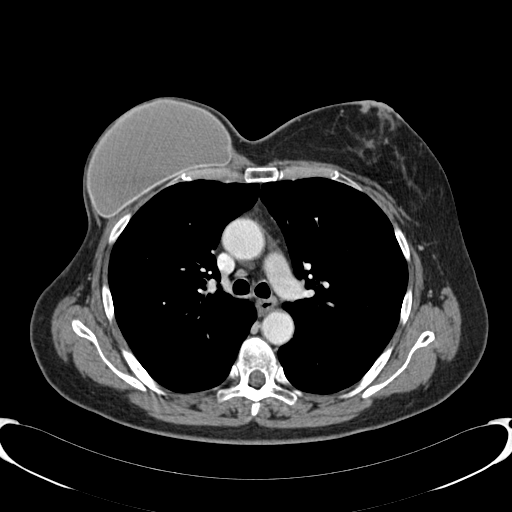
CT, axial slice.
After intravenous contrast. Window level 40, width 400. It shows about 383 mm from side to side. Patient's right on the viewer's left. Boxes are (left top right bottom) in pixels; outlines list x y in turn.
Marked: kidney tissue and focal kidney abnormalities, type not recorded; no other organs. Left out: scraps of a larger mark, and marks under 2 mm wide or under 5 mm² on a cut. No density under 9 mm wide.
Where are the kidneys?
No kidney is on this slice, which lies roughly 17 cm above the level of the kidneys.
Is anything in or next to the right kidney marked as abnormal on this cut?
No.
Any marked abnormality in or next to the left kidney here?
No.